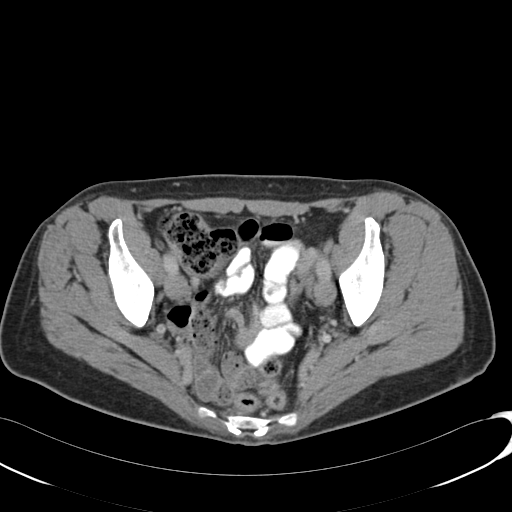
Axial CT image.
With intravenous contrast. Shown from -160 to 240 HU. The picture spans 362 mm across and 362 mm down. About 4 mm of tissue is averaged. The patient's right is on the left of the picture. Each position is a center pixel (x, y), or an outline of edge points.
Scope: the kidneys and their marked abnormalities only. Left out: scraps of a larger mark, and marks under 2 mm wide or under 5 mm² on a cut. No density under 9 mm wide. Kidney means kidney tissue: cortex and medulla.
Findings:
The slice lies below the level of the kidneys, by about 15 cm; no kidney tissue is cut.